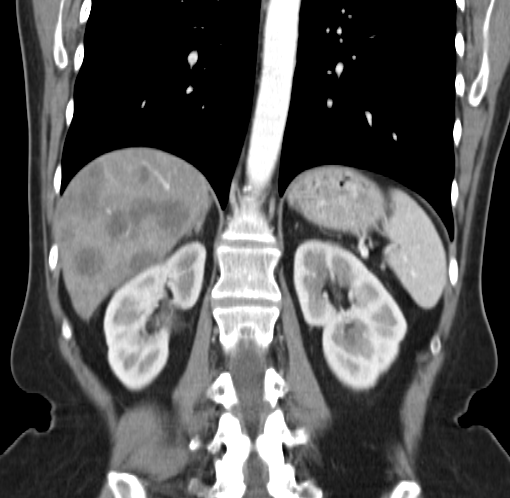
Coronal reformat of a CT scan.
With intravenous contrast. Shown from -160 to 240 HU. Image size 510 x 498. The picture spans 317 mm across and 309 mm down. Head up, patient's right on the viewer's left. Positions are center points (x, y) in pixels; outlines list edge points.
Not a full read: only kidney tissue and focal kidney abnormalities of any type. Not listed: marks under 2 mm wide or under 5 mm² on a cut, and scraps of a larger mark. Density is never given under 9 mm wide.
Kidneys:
Right kidney tissue: outline (190, 243) (201, 244) (205, 247) (206, 250) (204, 278) (200, 294) (193, 306) (183, 309) (174, 302) (175, 298) (172, 291) (165, 284) (157, 289) (159, 291) (157, 300) (153, 306) (145, 314) (142, 315) (141, 317) (143, 319) (146, 319) (145, 334) (147, 336) (151, 336) (161, 328) (166, 328) (168, 330) (169, 342) (167, 347) (169, 351) (164, 366) (154, 380) (140, 389) (130, 389) (120, 381) (108, 360) (108, 346) (106, 343) (104, 328) (104, 319) (108, 304) (114, 298) (114, 294) (134, 276) (163, 263) (171, 255) (175, 254) (180, 247). Left kidney tissue: outline (308, 240) (319, 240) (327, 245) (337, 247) (359, 259) (382, 283) (385, 289) (397, 304) (406, 321) (407, 329) (405, 337) (399, 344) (399, 349) (395, 358) (388, 370) (383, 373) (376, 380) (375, 384) (371, 387) (354, 388) (346, 385) (339, 379) (333, 371) (325, 355) (323, 348) (324, 328) (322, 326) (309, 325) (304, 317) (295, 286) (294, 259) (299, 247).
No focal abnormality is marked in the right kidney on this image.